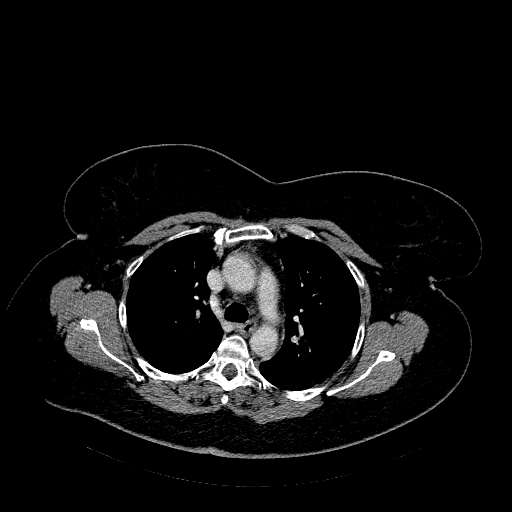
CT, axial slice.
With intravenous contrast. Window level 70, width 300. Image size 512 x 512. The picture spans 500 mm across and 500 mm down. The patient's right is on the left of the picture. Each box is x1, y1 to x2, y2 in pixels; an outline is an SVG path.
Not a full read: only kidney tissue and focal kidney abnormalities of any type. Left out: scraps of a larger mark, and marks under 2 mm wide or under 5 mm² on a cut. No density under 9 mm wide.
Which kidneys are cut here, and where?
No kidney is on this slice, which lies roughly 18 cm above the level of the kidneys.
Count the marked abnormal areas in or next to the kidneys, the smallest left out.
None.